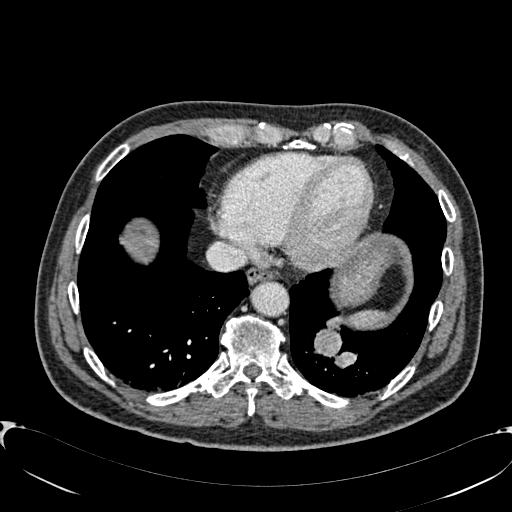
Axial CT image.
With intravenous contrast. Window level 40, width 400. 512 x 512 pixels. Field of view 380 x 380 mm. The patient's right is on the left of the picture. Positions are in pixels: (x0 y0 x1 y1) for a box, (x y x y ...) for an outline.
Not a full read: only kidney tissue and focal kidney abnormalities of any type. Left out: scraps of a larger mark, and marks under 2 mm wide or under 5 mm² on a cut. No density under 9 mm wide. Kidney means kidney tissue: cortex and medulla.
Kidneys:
This slice is about 6 cm above the level of the kidney and shows no kidney.